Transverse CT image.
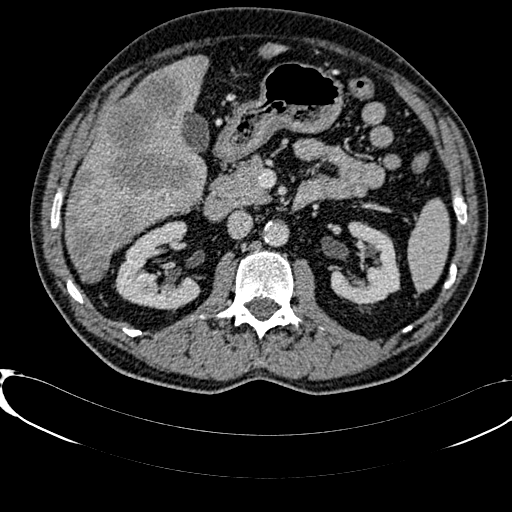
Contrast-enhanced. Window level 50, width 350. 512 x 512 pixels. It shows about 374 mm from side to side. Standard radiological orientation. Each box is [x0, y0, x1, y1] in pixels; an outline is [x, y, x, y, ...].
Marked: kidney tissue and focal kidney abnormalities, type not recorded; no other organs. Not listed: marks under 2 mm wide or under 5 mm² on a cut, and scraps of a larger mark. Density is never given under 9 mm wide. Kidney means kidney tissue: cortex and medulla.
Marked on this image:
Right kidney tissue: [115, 220, 201, 310]; the slice crosses its mid portion. The left renal parenchyma is at [329, 221, 402, 306]; the slice crosses its mid portion.
- Area marked in the left renal sinus, at [365, 247, 373, 257]; only its edge is cut here; lesion or part of the collecting system, not told apart.
No lesion is recorded in the right kidney on this cut.